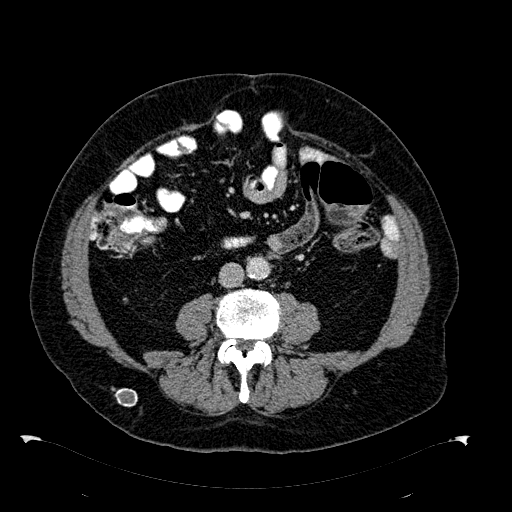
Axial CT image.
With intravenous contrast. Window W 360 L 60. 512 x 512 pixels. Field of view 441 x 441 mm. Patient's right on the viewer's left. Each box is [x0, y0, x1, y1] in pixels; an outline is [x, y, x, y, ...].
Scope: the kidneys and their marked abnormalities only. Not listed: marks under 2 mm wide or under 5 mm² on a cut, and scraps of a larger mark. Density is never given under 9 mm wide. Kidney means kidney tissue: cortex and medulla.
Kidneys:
This slice is less than 3 cm below the level of the kidneys and shows no kidney.